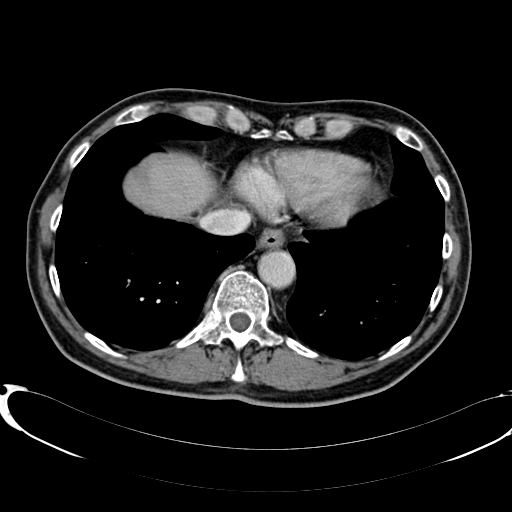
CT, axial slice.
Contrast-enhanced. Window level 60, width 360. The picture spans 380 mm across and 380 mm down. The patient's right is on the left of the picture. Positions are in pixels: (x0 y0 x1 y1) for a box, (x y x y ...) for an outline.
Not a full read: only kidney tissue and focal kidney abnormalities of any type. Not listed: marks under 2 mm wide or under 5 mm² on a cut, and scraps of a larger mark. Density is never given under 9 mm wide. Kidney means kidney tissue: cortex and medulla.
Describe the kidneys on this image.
This slice is about 9 cm above the level of the kidney and shows no kidney.